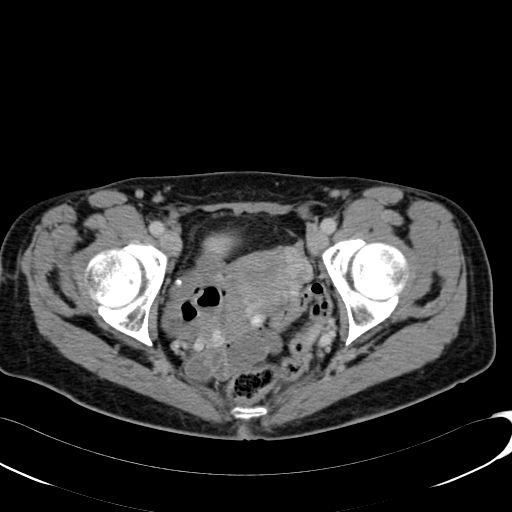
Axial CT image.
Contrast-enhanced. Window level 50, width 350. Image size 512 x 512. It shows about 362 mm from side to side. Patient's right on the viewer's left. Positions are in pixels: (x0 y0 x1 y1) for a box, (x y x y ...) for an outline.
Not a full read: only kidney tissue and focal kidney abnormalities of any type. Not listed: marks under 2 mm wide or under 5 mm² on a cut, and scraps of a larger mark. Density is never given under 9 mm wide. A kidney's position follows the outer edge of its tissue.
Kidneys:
This slice is roughly 18 cm below the level of the kidneys and shows no kidney.